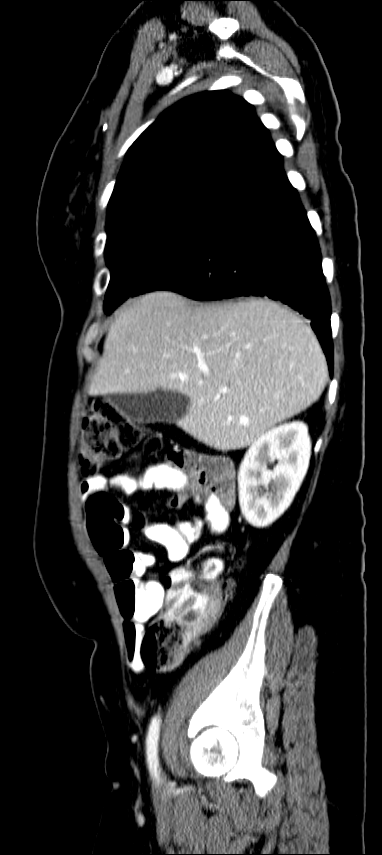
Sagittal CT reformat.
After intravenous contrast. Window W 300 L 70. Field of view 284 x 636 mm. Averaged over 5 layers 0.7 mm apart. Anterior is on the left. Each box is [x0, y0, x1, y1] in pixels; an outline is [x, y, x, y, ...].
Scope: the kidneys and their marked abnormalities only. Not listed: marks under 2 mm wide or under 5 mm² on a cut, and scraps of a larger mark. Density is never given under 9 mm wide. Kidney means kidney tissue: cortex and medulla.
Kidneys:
Right kidney tissue: outline [289, 421, 303, 422, 308, 428, 308, 433, 311, 440, 311, 454, 309, 458, 307, 472, 288, 509, 270, 526, 257, 528, 252, 526, 246, 520, 239, 504, 239, 469, 249, 447, 257, 438, 267, 431].
The right kidney shows no marked focal lesion here.